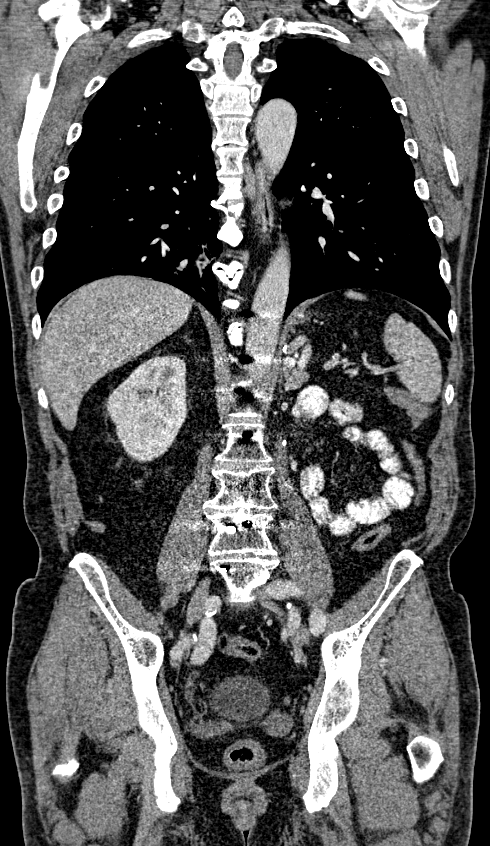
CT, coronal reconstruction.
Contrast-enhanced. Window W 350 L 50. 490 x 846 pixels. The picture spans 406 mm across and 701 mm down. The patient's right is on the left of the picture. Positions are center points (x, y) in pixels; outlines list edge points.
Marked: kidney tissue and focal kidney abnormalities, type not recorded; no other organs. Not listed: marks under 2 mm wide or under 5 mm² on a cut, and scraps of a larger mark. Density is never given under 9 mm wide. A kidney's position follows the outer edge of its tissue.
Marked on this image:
Right kidney tissue: outline (163, 354) (175, 355) (184, 363) (186, 370) (184, 380) (186, 385) (187, 412) (178, 433) (171, 444) (162, 453) (162, 455) (145, 462) (137, 462) (130, 455) (126, 454) (121, 445) (116, 434) (116, 430) (111, 416) (107, 413) (107, 404) (110, 397) (118, 388) (119, 385) (126, 381) (137, 368) (154, 356). No left kidney on this image.
The right kidney shows no marked focal abnormality here.